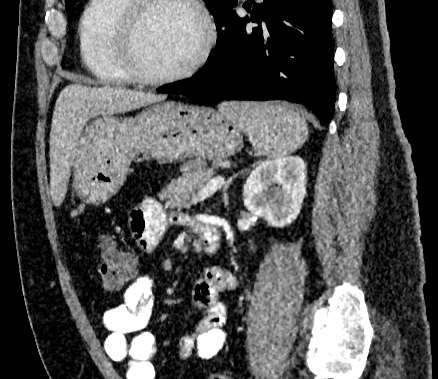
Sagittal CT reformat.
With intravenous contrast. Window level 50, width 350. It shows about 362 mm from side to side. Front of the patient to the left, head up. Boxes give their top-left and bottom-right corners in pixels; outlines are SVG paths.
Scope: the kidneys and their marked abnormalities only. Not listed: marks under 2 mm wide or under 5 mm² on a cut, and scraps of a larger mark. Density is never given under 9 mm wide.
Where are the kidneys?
Left kidney x1=242 y1=154 x2=308 y2=229.
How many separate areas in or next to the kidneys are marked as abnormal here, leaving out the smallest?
None to list on this cut.